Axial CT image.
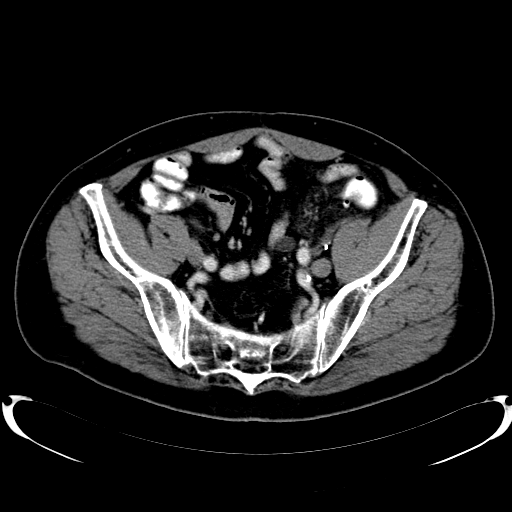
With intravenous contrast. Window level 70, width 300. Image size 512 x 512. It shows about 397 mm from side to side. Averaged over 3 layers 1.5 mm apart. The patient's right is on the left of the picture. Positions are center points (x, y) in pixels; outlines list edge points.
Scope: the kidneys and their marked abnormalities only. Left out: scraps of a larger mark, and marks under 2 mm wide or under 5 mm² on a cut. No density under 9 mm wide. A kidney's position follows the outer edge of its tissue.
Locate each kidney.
This slice is roughly 9 cm below the level of the kidneys and shows no kidney.
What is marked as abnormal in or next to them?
None.